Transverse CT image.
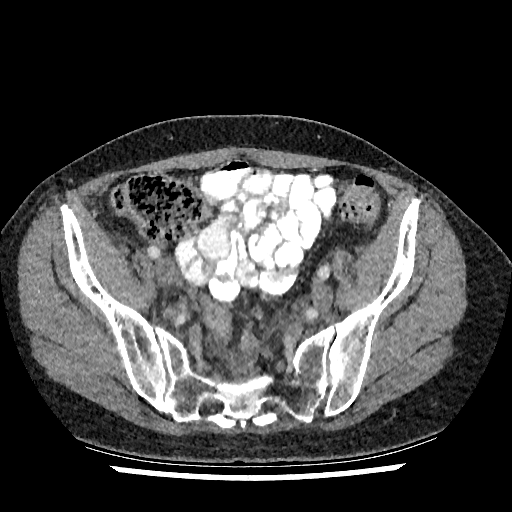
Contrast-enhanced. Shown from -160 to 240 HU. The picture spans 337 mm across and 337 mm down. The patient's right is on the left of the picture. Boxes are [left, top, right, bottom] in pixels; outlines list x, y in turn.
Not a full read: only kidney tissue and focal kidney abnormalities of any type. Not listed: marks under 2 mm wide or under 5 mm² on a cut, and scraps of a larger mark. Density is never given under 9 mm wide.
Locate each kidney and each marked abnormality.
The slice lies below the level of the kidneys, by about 10 cm; no kidney tissue is cut.